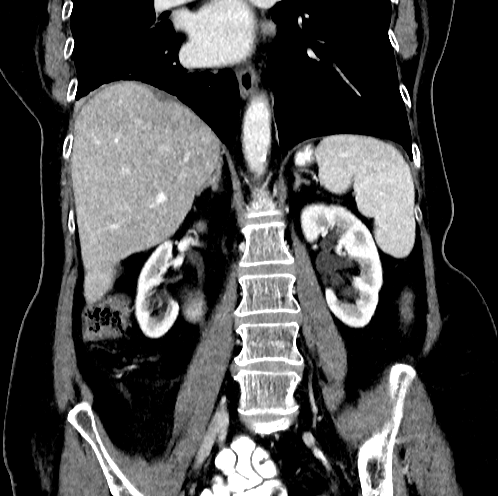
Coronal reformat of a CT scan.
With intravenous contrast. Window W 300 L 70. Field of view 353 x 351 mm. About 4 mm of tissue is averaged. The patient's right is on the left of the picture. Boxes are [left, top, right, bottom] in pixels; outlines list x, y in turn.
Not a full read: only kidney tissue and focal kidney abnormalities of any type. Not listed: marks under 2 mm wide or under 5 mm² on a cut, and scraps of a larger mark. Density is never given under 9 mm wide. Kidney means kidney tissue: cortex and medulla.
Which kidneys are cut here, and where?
Right kidney tissue: outline [166, 241, 171, 242, 172, 255, 168, 263, 168, 267, 161, 274, 157, 284, 152, 288, 150, 294, 150, 312, 155, 316, 157, 315, 164, 311, 169, 306, 169, 303, 171, 301, 175, 301, 177, 303, 177, 314, 173, 323, 166, 332, 162, 336, 154, 338, 148, 336, 142, 330, 138, 318, 135, 314, 138, 295, 137, 287, 141, 275, 148, 261, 153, 255, 155, 249]. Left kidney tissue: outline [316, 205, 336, 206, 339, 208, 343, 208, 364, 225, 368, 229, 373, 238, 381, 263, 382, 284, 378, 294, 378, 301, 374, 313, 363, 328, 354, 328, 347, 325, 329, 307, 326, 301, 326, 290, 330, 290, 333, 291, 338, 296, 338, 298, 344, 302, 350, 304, 358, 304, 360, 302, 359, 279, 362, 274, 362, 271, 359, 263, 354, 259, 347, 248, 347, 243, 341, 241, 344, 235, 338, 228, 333, 227, 326, 234, 320, 234, 317, 238, 313, 240, 306, 237, 301, 225, 302, 214, 307, 208].
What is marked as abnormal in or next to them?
No focal abnormality is recorded in either kidney on this cut.